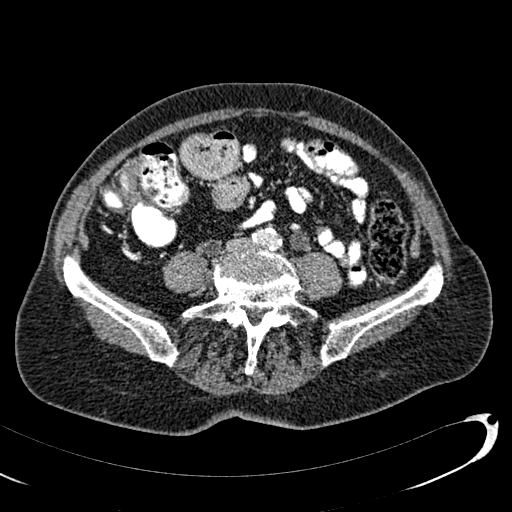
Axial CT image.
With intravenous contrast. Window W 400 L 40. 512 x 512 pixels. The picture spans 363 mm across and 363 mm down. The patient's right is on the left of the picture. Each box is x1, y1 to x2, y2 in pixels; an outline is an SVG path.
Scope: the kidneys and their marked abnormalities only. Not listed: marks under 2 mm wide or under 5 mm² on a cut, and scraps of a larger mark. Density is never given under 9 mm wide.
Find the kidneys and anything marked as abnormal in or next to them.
This slice is less than 3 cm below the level of the kidneys and shows no kidney.